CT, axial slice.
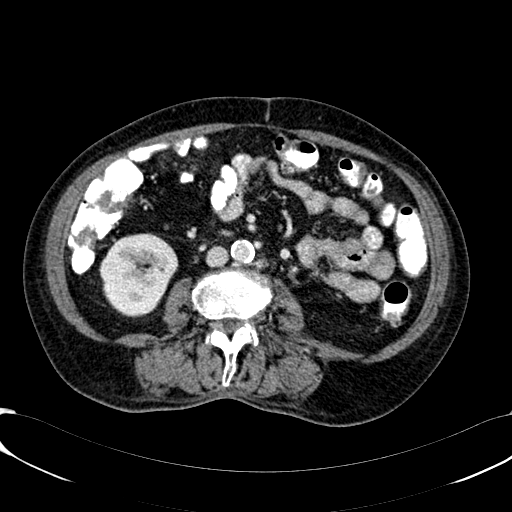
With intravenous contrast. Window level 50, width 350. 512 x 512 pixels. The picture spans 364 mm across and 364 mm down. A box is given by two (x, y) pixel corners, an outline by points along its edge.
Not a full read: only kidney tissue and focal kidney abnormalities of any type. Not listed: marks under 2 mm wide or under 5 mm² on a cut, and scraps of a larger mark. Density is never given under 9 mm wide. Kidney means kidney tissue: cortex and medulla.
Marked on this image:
Right kidney (99, 232)-(180, 316). This cut lies at the very end of the left kidney.
No focal abnormality is marked in the right kidney on this image.